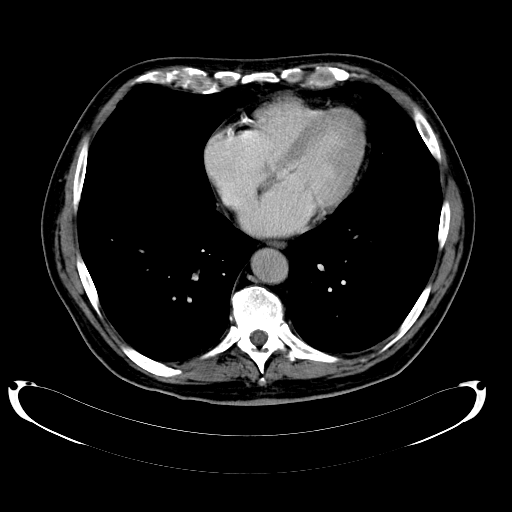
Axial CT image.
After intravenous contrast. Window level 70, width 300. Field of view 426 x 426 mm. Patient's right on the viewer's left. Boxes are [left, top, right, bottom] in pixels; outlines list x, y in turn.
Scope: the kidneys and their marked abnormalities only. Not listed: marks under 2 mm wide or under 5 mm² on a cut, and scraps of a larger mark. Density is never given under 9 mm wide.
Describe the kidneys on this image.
This slice is about 7 cm above the level of the kidneys and shows no kidney.